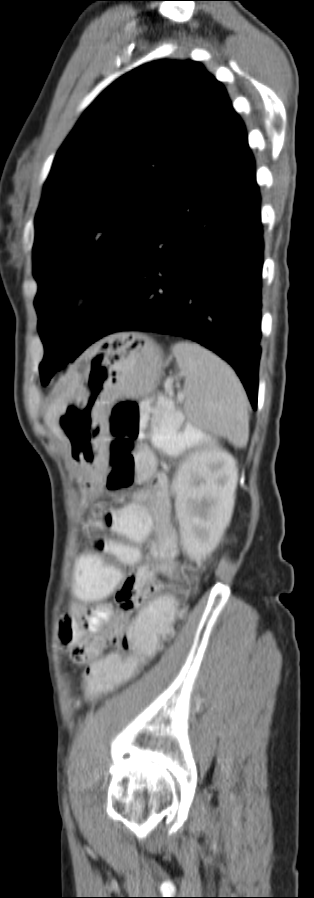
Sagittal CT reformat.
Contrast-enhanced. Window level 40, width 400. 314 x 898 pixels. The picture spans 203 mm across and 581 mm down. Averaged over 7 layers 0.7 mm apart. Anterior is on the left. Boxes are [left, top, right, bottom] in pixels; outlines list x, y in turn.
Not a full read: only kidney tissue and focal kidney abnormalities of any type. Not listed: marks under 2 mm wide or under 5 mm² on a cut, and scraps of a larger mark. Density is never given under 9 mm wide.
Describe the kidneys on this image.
Left kidney [171, 446, 239, 563].
No lesion is recorded in the left kidney on this cut.